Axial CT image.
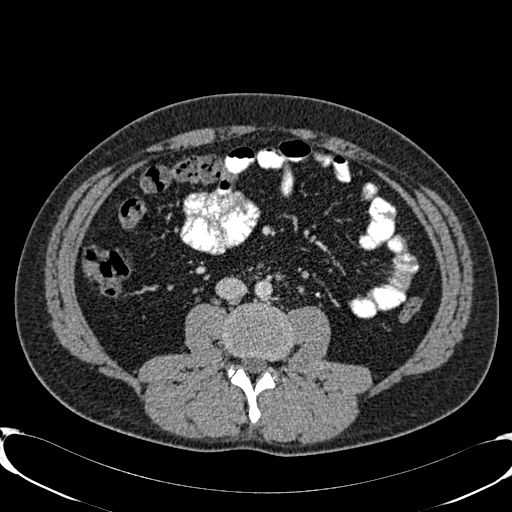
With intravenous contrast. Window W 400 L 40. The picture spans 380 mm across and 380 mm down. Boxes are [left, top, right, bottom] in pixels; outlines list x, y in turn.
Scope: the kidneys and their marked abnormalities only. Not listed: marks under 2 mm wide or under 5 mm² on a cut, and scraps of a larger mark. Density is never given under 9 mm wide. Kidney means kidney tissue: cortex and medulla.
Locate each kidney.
The slice lies below the level of the kidneys, by less than 3 cm; no kidney tissue is cut.
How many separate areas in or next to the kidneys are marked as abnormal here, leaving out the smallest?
None.